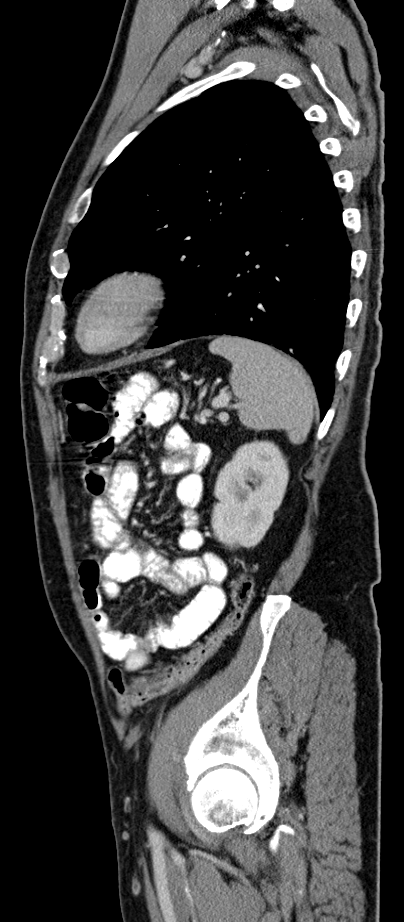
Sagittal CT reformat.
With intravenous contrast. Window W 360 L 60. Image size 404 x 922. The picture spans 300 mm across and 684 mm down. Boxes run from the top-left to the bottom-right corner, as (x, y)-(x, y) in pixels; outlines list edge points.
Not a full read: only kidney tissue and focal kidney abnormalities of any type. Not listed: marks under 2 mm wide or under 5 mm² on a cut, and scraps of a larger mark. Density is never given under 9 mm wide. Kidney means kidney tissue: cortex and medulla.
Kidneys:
Left kidney tissue: outline (258, 441) (267, 441) (274, 445) (285, 459) (289, 467) (286, 489) (282, 498) (281, 506) (274, 514) (273, 522) (258, 544) (252, 547) (240, 547) (237, 549) (228, 549) (216, 538) (216, 532) (211, 521) (213, 508) (218, 503) (214, 488) (218, 476) (231, 458) (247, 444).
No focal abnormality is marked in the left kidney on this image.